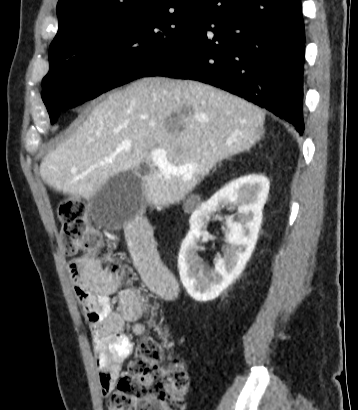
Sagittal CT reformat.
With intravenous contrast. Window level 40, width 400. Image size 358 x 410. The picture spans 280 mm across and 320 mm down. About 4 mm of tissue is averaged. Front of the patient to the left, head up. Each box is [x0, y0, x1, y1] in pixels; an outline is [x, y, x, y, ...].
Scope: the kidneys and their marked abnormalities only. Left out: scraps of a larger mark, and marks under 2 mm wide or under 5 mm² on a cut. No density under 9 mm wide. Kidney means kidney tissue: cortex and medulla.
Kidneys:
Right kidney tissue: outline [251, 173, 262, 174, 269, 180, 268, 196, 265, 201, 263, 209, 262, 222, 260, 225, 260, 234, 256, 241, 253, 254, 251, 255, 250, 260, 246, 265, 245, 270, 240, 278, 234, 282, 227, 291, 212, 301, 203, 303, 196, 302, 192, 300, 182, 284, 178, 269, 178, 255, 182, 242, 185, 239, 191, 227, 191, 215, 199, 209, 202, 203, 209, 199, 225, 184, 234, 179].
The right kidney has a focal lesion of 17 by 13 mm, anterior part, at [182, 194, 203, 215]; average density 45 HU, hypodense to the adjacent parenchyma (175 HU).